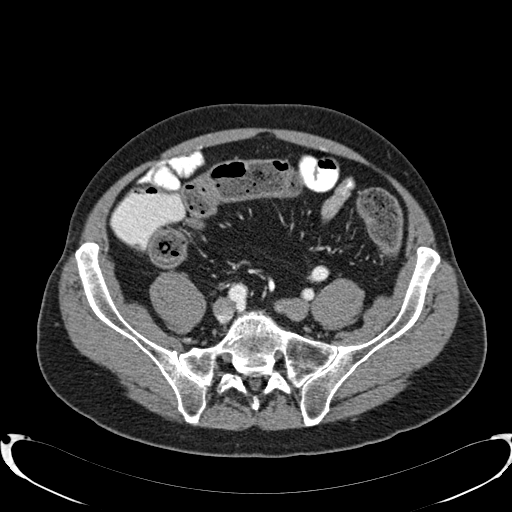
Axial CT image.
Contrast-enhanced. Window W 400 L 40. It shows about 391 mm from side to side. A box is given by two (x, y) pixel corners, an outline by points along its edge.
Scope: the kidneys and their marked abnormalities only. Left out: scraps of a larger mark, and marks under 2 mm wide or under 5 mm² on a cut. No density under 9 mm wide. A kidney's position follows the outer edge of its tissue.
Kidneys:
The slice lies below the level of the kidney, by about 6 cm; no kidney tissue is cut.